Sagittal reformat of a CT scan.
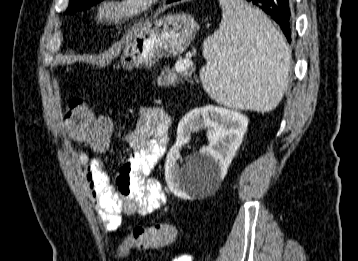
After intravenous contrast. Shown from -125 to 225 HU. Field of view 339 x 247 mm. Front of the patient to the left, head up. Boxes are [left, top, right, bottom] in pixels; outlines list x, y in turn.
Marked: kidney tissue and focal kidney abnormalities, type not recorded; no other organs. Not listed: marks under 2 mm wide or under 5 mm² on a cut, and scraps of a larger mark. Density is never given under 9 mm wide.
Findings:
Left kidney tissue: outline [206, 105, 217, 106, 221, 108, 223, 111, 238, 111, 245, 114, 248, 120, 247, 130, 245, 132, 241, 146, 234, 156, 227, 170, 222, 182, 218, 165, 213, 162, 210, 157, 200, 152, 209, 142, 207, 131, 199, 130, 196, 133, 192, 134, 189, 141, 182, 148, 177, 156, 177, 160, 182, 165, 184, 165, 180, 173, 179, 179, 181, 190, 189, 196, 191, 196, 190, 200, 183, 200, 178, 198, 171, 192, 166, 182, 165, 166, 167, 155, 176, 142, 177, 127, 185, 114, 187, 114, 193, 108, 200, 108].
Focal abnormality of the left kidney, lower third, 46 by 40 mm, outline [191, 152, 202, 152, 208, 155, 216, 163, 218, 163, 220, 169, 222, 182, 218, 191, 212, 196, 208, 196, 203, 200, 191, 198, 183, 193, 180, 187, 180, 171, 186, 163, 186, 157]; attenuation near 10 HU, close to water in density.